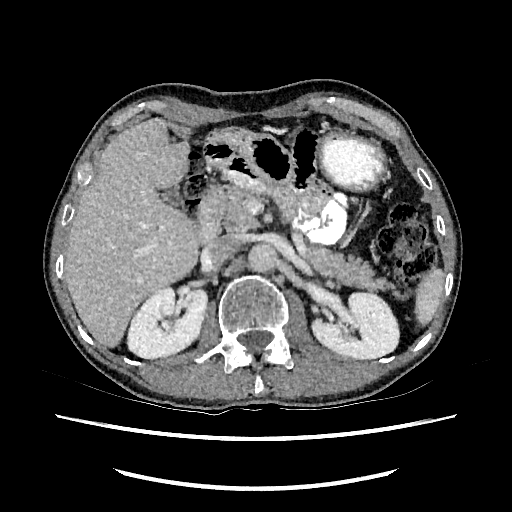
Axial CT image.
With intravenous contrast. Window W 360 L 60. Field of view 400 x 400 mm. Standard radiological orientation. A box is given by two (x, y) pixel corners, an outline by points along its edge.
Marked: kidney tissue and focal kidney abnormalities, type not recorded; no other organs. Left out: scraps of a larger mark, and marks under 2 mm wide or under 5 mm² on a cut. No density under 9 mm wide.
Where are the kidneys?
The right renal parenchyma is at (125, 287)-(209, 361), cut through its middle third. Left kidney (310, 291)-(402, 361), at the level of its middle third.
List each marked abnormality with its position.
No focal abnormality is marked in either kidney on this image.